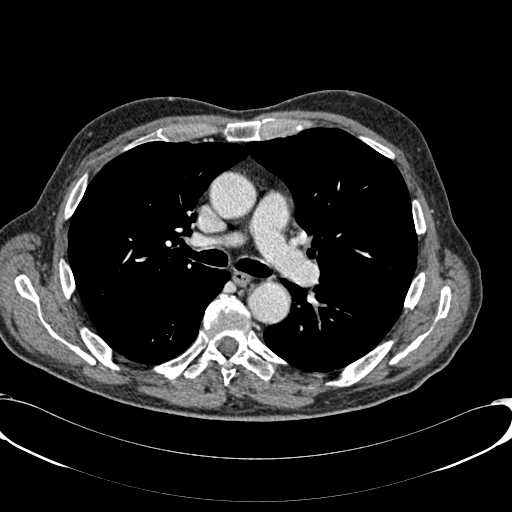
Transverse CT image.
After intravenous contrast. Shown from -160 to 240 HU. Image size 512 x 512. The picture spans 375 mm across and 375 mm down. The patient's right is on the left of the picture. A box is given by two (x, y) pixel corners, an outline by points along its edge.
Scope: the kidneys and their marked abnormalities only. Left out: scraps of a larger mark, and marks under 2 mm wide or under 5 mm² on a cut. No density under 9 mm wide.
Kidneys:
This slice is roughly 16 cm above the level of the kidneys and shows no kidney.